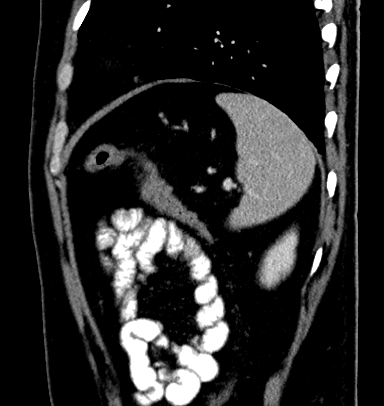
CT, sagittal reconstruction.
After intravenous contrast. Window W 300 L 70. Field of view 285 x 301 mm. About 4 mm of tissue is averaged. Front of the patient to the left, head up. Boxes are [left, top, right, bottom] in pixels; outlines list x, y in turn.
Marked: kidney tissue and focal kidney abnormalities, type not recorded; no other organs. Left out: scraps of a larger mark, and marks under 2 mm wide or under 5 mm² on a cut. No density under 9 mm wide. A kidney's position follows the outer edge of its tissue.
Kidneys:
Left kidney [258, 230, 300, 288].
The left kidney shows no marked focal lesion here.